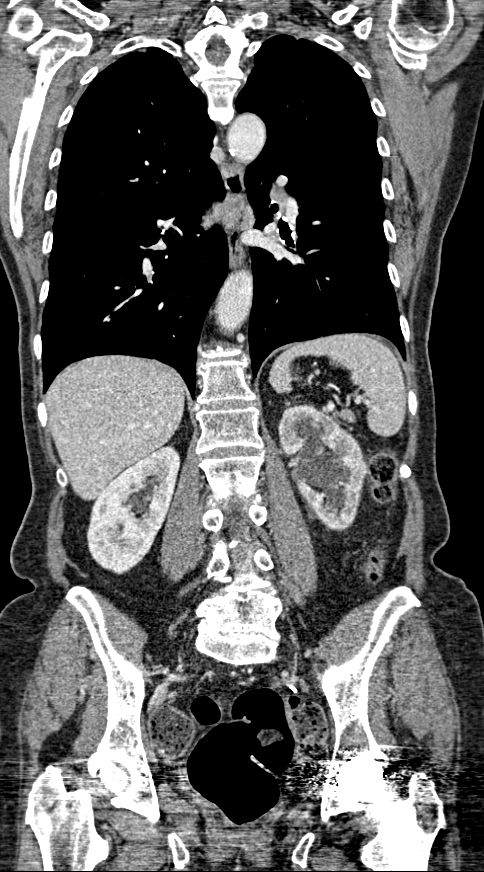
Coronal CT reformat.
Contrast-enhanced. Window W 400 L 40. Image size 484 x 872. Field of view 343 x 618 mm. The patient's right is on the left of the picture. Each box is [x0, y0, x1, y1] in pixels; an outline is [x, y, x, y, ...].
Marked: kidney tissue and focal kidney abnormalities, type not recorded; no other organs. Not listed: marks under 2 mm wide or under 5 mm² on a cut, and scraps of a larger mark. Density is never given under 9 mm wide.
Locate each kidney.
Right kidney [85, 444, 182, 575]. The left renal parenchyma is at [277, 403, 370, 534].
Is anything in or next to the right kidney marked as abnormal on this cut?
Yes. Abnormality of the right kidney, 6 mm, at [129, 482, 139, 491].
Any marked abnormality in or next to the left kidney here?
No. No focal abnormality is marked in the left kidney on this image.